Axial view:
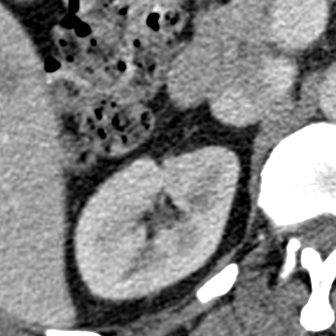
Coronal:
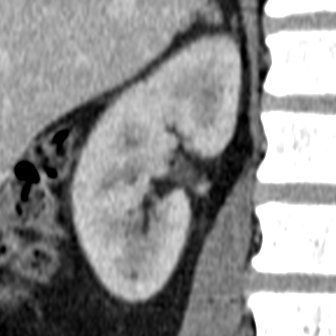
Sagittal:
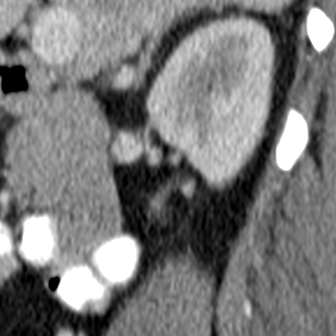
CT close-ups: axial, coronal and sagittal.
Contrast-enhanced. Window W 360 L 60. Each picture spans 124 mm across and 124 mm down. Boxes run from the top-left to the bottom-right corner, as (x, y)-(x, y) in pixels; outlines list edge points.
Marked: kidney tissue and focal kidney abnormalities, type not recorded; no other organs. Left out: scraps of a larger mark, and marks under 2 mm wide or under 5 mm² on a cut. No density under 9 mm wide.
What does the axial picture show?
Right kidney (74, 143)-(241, 303).
No lesion is recorded in the right kidney on this cut.
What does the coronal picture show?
Right kidney (69, 34)-(243, 309).
No lesion is recorded in the right kidney on this cut.
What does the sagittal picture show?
Right kidney (144, 12)-(277, 186).
The right kidney shows no marked lesion here.